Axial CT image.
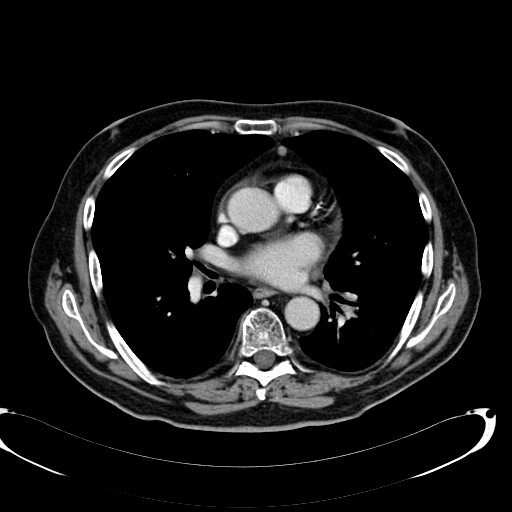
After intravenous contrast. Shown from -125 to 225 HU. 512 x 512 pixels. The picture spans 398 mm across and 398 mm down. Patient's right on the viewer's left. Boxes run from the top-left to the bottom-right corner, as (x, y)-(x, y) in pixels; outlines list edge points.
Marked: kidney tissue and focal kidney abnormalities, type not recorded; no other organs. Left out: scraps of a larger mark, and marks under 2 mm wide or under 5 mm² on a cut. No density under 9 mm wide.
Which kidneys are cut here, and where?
This slice is about 13 cm above the level of the kidneys and shows no kidney.
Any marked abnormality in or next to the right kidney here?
No.
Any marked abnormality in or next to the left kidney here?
No.